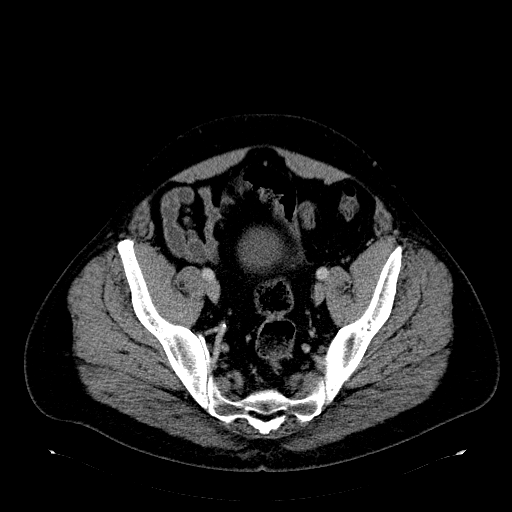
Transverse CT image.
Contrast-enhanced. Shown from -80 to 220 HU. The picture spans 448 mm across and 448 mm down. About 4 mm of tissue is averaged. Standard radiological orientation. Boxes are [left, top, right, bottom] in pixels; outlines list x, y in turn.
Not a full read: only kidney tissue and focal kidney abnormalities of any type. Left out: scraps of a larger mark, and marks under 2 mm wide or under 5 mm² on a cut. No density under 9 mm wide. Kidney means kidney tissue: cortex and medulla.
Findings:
This slice is about 14 cm below the level of the kidneys and shows no kidney.